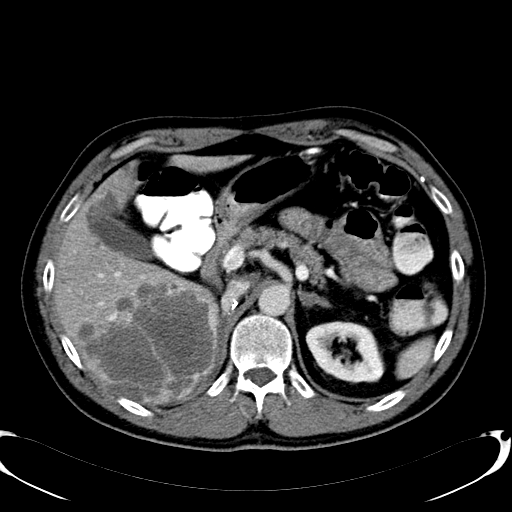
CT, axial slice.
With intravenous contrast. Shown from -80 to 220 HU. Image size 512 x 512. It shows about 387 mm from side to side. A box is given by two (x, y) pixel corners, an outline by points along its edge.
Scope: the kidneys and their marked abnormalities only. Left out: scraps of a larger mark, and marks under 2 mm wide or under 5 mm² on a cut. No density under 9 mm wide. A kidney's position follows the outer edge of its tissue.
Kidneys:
There is no right kidney. Left kidney (304, 319)-(386, 384).
No focal abnormality is marked in the left kidney on this image.